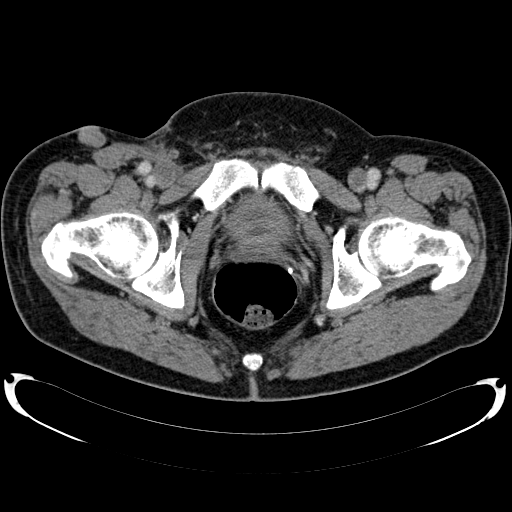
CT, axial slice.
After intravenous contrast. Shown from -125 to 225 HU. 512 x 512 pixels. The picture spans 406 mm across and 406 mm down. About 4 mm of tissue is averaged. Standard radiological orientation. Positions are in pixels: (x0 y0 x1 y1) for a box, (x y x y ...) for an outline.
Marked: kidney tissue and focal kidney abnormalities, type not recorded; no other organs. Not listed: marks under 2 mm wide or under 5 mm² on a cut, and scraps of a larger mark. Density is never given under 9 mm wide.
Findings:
This slice is roughly 19 cm below the level of the kidneys and shows no kidney.